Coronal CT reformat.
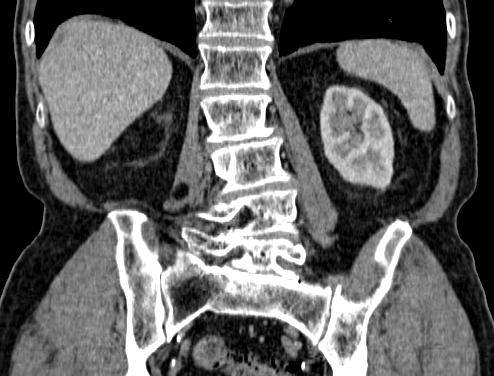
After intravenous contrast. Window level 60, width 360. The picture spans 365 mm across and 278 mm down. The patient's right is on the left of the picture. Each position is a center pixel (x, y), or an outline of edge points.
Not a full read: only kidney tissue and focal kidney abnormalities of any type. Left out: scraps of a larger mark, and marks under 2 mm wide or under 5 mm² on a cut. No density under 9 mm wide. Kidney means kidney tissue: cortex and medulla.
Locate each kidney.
The right kidney is not seen on this cut. Left kidney tissue: outline (335, 83) (340, 85) (347, 85) (349, 87) (359, 87) (370, 95) (378, 104) (380, 104) (386, 112) (388, 122) (391, 126) (392, 139) (394, 141) (394, 160) (392, 162) (391, 183) (385, 189) (377, 189) (372, 185) (355, 185) (351, 181) (347, 181) (331, 164) (331, 162) (326, 156) (325, 146) (323, 144) (322, 136) (320, 134) (320, 112) (323, 107) (323, 100) (325, 98) (327, 88).
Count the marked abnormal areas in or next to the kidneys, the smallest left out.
None.
The left kidney shows no marked focal lesion here.